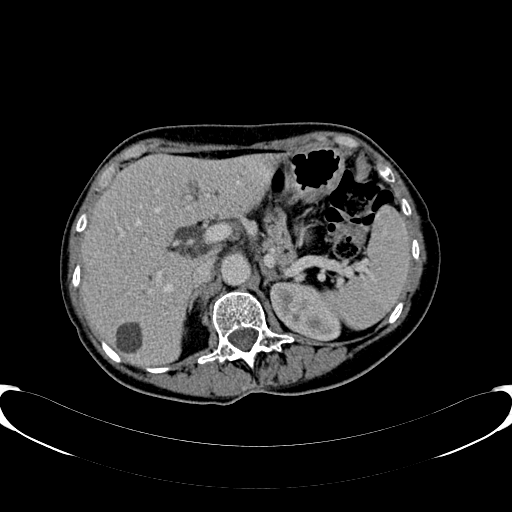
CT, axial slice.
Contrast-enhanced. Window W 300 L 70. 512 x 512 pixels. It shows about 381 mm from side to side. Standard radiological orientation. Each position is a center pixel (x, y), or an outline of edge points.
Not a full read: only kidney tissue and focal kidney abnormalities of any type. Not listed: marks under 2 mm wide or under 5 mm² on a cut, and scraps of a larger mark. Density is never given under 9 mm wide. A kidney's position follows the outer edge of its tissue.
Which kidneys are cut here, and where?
This cut lies at the very end of the right kidney. Left kidney tissue: outline (277, 282) (301, 284) (315, 288) (320, 296) (332, 308) (336, 315) (341, 325) (339, 336) (329, 341) (317, 341) (293, 332) (284, 325) (276, 316) (272, 307) (270, 297) (270, 289), at the level of its upper third.
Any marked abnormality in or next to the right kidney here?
No.
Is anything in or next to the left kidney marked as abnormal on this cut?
No. No focal abnormality is recorded in the left kidney on this cut.